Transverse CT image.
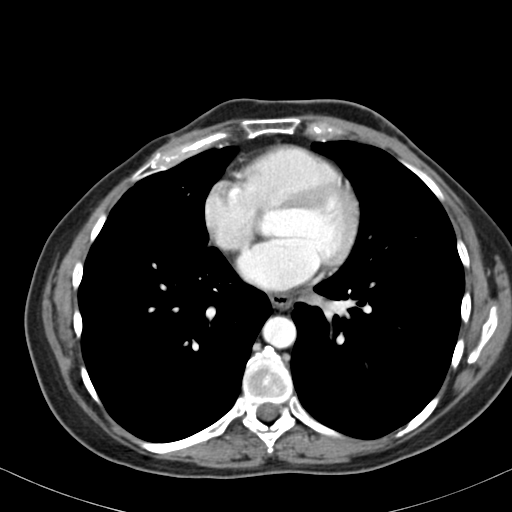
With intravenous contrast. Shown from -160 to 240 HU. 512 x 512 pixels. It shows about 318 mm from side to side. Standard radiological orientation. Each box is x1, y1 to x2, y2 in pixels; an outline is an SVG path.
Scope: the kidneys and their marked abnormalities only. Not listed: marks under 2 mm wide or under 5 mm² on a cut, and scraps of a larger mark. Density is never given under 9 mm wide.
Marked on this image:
This slice is roughly 10 cm above the level of the kidneys and shows no kidney.